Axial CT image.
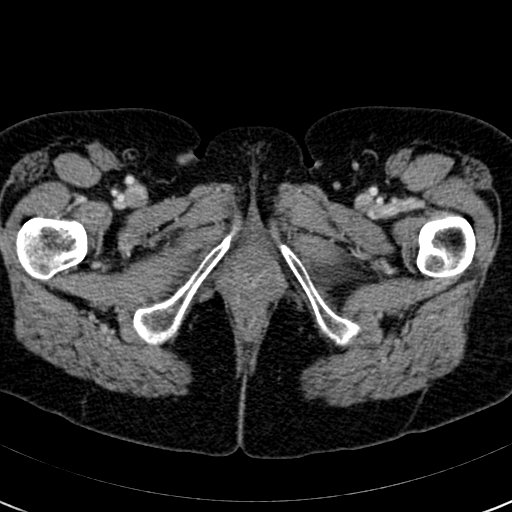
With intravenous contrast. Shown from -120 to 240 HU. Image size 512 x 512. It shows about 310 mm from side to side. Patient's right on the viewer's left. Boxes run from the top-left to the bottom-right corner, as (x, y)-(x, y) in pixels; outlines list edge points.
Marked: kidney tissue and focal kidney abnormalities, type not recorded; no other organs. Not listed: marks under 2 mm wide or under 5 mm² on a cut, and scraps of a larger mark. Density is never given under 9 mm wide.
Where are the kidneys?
This slice is about 25 cm below the level of the kidneys and shows no kidney.
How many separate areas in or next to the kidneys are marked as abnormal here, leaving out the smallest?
None.